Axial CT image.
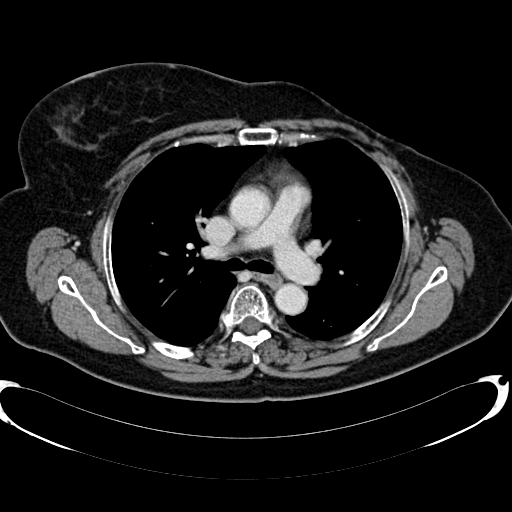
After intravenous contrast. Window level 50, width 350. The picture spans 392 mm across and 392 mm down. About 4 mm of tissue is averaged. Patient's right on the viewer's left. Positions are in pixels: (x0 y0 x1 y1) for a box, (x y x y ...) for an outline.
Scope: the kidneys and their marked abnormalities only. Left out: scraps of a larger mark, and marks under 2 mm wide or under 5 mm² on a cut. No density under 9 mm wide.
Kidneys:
This slice is about 14 cm above the level of the kidneys and shows no kidney.